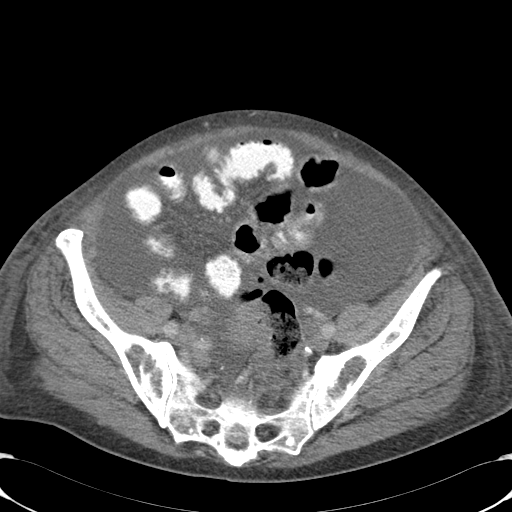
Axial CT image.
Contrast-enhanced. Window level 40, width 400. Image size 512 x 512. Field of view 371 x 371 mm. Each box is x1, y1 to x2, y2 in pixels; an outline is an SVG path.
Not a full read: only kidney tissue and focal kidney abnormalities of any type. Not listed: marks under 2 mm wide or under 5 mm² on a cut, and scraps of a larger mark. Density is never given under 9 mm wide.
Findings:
The slice lies below the level of the kidneys, by roughly 8 cm; no kidney tissue is cut.